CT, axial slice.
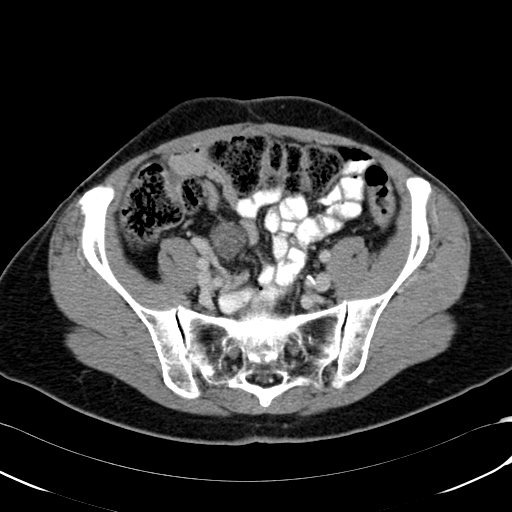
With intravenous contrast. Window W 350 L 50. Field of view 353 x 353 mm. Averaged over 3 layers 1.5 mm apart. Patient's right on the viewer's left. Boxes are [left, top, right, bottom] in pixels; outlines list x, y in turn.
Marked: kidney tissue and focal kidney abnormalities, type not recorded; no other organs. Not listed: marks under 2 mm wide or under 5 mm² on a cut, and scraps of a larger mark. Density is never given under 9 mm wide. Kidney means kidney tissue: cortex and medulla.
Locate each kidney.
No kidney is on this slice, which lies about 8 cm below the level of the kidneys.
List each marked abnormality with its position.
None.